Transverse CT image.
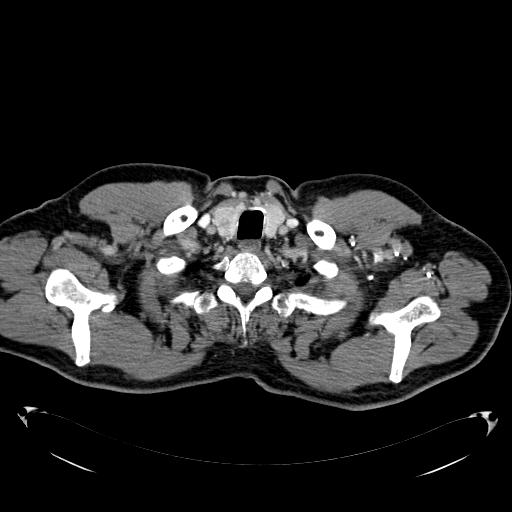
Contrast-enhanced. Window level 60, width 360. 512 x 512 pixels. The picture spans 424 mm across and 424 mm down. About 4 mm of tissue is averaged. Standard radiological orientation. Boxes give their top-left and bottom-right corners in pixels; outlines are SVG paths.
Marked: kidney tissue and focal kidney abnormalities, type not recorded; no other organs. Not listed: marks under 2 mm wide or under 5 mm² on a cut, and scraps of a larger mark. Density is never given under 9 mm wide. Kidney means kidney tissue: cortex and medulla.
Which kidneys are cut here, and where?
This slice is about 27 cm above the level of the kidney and shows no kidney.
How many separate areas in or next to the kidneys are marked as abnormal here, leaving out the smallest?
None.